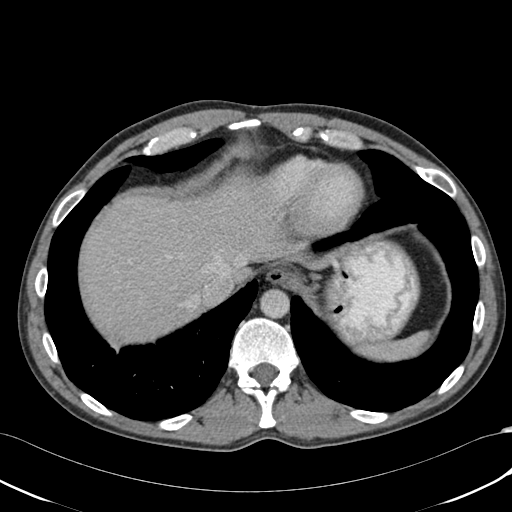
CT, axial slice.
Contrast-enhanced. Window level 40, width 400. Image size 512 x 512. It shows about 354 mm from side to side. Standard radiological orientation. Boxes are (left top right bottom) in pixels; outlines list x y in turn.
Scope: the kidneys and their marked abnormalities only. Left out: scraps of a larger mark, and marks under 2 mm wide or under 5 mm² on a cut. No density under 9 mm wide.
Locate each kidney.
This slice is about 5 cm above the level of the kidneys and shows no kidney.
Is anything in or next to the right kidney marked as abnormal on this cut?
No.
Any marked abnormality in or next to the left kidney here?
No.